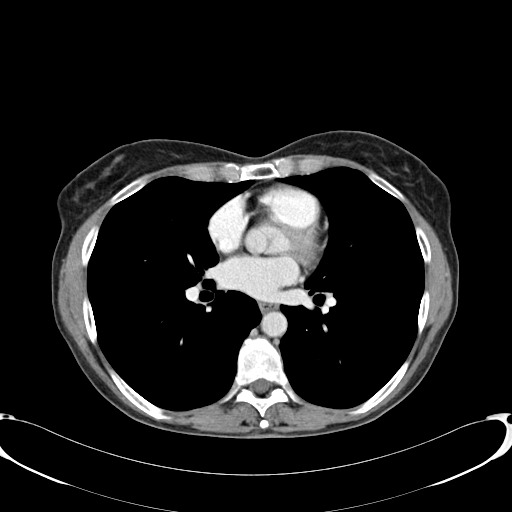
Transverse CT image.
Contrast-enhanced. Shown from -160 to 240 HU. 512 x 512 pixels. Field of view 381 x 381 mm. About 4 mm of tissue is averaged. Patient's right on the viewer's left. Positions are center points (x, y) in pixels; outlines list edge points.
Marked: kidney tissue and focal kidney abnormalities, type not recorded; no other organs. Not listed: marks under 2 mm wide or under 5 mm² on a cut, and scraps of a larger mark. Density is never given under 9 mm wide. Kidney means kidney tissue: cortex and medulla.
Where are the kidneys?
This slice is about 11 cm above the level of the kidneys and shows no kidney.
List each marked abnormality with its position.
None.